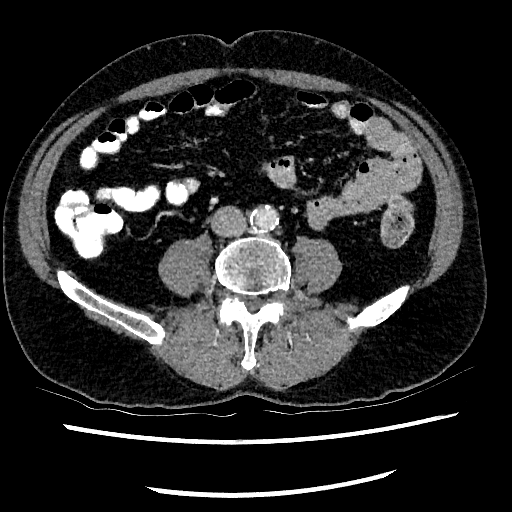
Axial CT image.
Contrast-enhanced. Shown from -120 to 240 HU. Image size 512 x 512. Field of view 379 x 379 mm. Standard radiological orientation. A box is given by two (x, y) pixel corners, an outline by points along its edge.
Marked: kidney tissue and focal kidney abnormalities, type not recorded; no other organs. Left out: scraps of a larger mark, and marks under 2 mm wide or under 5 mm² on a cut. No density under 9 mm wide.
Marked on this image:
This slice is roughly 3 cm below the level of the kidneys and shows no kidney.